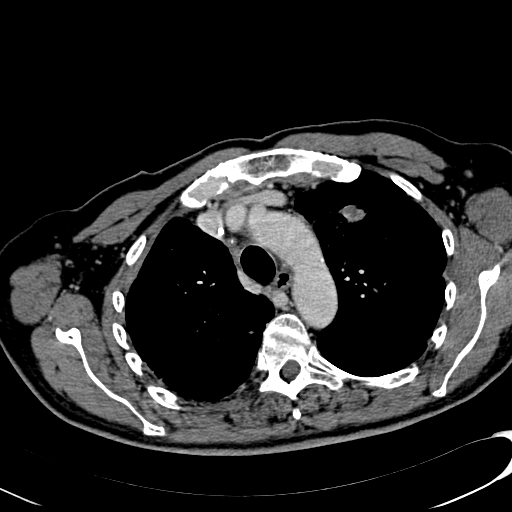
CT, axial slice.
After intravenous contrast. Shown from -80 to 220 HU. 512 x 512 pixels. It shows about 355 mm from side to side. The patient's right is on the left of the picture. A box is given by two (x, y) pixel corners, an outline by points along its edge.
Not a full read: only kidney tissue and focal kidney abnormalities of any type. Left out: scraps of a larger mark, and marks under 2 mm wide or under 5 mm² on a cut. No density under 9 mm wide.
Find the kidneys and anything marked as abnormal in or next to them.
This slice is about 19 cm above the level of the kidneys and shows no kidney.